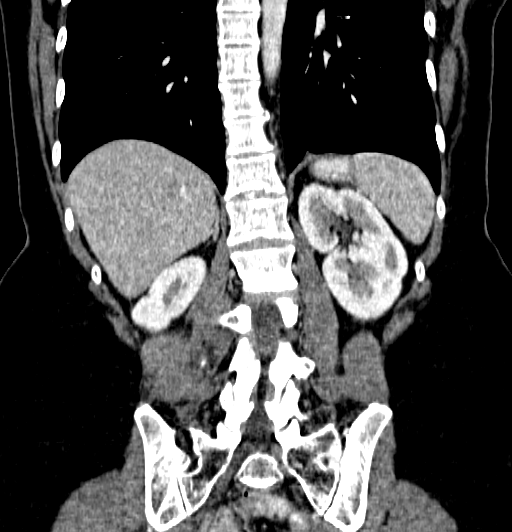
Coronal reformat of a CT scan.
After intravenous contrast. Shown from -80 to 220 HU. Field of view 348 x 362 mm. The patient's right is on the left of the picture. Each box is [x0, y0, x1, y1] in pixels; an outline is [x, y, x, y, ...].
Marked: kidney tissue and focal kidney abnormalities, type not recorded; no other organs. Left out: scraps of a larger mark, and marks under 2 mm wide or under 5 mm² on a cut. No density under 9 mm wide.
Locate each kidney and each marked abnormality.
Right kidney tissue: outline [193, 256, 197, 256, 205, 261, 205, 278, 196, 296, 184, 313, 173, 318, 171, 322, 160, 331, 145, 329, 135, 324, 130, 317, 131, 312, 136, 306, 137, 302, 149, 292, 157, 276, 173, 263, 179, 260, 183, 260, 185, 258, 191, 258]. Left kidney tissue: outline [307, 185, 322, 185, 327, 188, 332, 188, 334, 192, 338, 192, 339, 190, 349, 188, 364, 198, 369, 199, 369, 201, 379, 210, 383, 219, 402, 245, 406, 257, 408, 259, 407, 274, 402, 281, 400, 293, 394, 304, 389, 307, 385, 313, 377, 318, 373, 318, 371, 320, 363, 320, 361, 318, 356, 318, 347, 313, 337, 297, 331, 291, 326, 282, 323, 271, 323, 263, 328, 256, 330, 254, 338, 253, 343, 254, 349, 265, 349, 270, 351, 273, 360, 265, 359, 263, 356, 263, 352, 260, 353, 256, 348, 251, 349, 246, 355, 245, 357, 243, 357, 239, 362, 236, 362, 229, 357, 225, 353, 219, 348, 216, 342, 216, 340, 218, 341, 220, 337, 223, 330, 223, 328, 225, 329, 228, 333, 232, 337, 232, 337, 235, 340, 239, 337, 251, 321, 252, 312, 247, 306, 238, 305, 231, 300, 222, 298, 212, 301, 194, 305, 186].
No focal lesion is recorded in either kidney on this cut.